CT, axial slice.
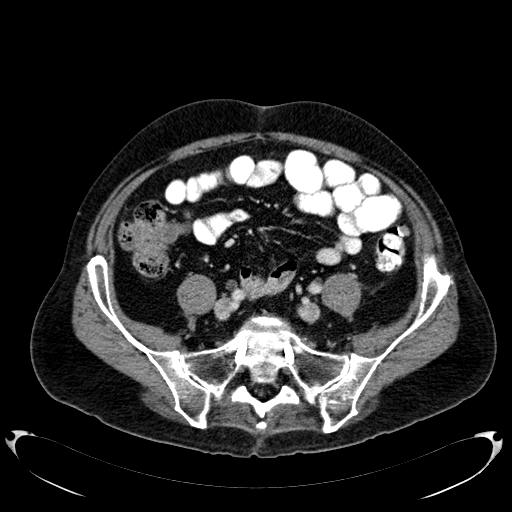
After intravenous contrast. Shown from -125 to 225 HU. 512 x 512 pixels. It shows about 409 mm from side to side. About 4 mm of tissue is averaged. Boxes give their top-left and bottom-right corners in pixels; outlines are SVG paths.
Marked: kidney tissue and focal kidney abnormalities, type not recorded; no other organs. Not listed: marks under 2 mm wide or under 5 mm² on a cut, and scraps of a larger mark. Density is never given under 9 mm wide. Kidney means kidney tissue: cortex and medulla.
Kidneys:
The slice lies below the level of the kidneys, by roughly 8 cm; no kidney tissue is cut.